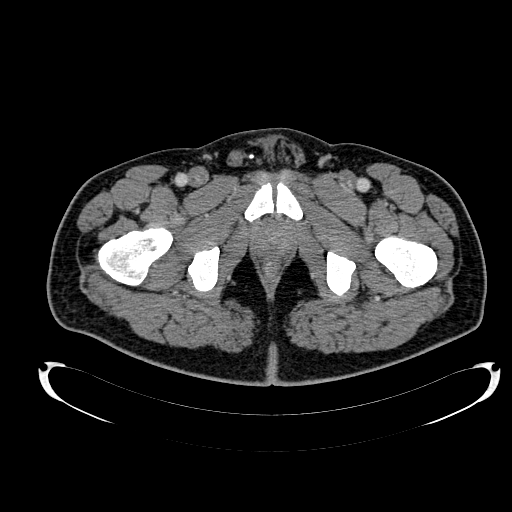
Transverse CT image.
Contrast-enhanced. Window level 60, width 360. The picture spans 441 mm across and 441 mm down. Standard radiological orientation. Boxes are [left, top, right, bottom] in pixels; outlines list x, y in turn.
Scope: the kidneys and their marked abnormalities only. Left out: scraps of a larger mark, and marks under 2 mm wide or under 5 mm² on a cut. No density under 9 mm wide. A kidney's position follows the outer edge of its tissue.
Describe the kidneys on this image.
The slice lies below the level of the kidneys, by roughly 20 cm; no kidney tissue is cut.